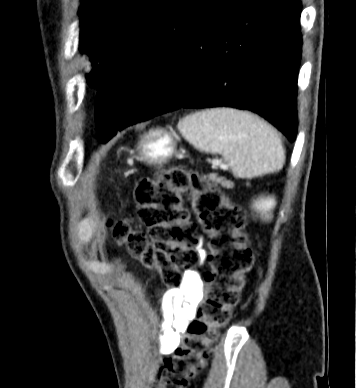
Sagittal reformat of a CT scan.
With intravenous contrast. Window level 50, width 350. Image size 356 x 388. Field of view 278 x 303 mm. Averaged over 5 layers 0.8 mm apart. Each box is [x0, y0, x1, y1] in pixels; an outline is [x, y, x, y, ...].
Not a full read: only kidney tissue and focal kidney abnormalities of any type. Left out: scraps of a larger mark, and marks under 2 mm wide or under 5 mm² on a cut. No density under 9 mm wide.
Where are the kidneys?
The left renal parenchyma is at [252, 195, 277, 220].
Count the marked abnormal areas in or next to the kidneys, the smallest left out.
None.
No focal abnormality is marked in the left kidney on this image.